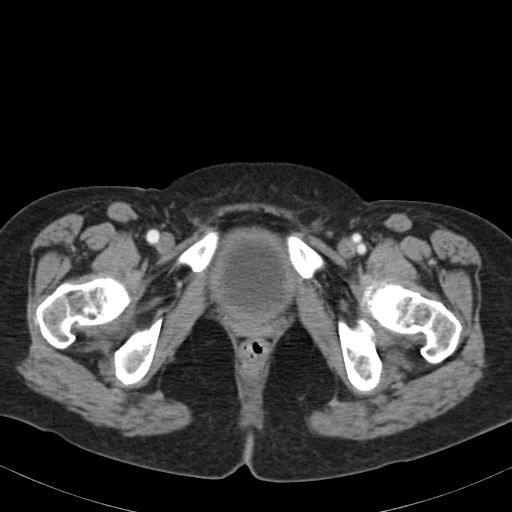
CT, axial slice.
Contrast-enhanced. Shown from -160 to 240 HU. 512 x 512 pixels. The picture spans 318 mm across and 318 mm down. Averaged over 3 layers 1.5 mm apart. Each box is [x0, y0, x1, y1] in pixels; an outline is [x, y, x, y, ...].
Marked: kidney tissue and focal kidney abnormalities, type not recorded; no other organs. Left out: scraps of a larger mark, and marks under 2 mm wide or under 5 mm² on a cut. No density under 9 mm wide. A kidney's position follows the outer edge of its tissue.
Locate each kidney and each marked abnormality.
This slice is roughly 21 cm below the level of the kidneys and shows no kidney.